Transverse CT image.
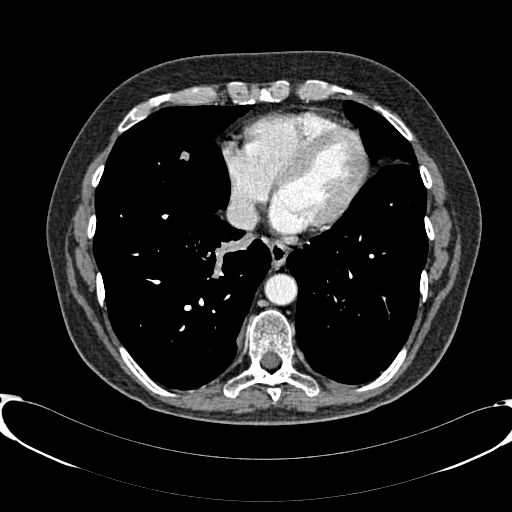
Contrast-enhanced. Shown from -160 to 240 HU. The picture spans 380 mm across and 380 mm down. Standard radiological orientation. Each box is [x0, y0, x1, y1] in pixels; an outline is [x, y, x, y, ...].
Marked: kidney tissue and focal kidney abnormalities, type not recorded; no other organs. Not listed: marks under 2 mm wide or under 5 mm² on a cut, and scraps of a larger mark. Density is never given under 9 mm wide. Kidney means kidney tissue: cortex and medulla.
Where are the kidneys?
No kidney is on this slice, which lies about 11 cm above the level of the kidneys.
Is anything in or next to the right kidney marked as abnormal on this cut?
No.
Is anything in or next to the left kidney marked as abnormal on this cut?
No.